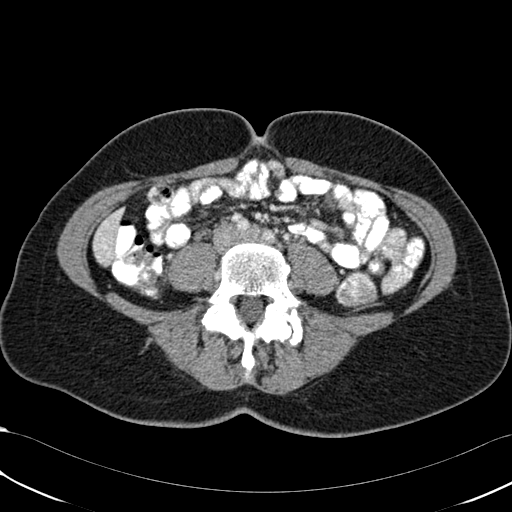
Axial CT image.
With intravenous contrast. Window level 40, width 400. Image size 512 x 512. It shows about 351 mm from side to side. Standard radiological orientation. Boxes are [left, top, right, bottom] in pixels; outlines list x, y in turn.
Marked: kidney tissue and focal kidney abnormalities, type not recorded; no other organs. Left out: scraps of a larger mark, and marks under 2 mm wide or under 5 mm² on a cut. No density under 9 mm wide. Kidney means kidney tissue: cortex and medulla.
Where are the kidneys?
No kidney is on this slice, which lies about 3 cm below the level of the kidneys.
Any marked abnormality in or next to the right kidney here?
No.
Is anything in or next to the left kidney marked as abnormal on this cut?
No.